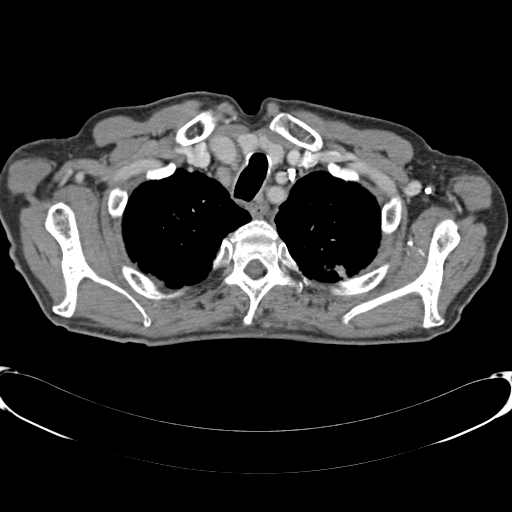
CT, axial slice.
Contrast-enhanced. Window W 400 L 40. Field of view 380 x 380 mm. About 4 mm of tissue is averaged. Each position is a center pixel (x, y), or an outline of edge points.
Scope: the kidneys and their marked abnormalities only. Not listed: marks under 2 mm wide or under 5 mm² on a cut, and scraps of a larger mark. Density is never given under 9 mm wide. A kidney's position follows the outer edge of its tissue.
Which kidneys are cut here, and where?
No kidney is on this slice, which lies about 24 cm above the level of the kidneys.
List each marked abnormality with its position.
None.